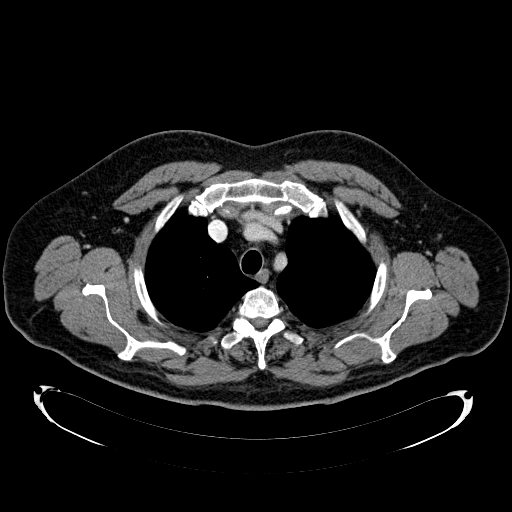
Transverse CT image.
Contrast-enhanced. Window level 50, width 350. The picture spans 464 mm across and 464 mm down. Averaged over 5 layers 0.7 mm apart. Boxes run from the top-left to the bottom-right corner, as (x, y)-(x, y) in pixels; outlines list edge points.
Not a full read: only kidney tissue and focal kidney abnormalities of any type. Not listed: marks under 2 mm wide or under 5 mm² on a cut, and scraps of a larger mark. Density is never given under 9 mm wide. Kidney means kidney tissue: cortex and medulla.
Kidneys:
The slice lies above the level of the kidneys, by about 24 cm; no kidney tissue is cut.